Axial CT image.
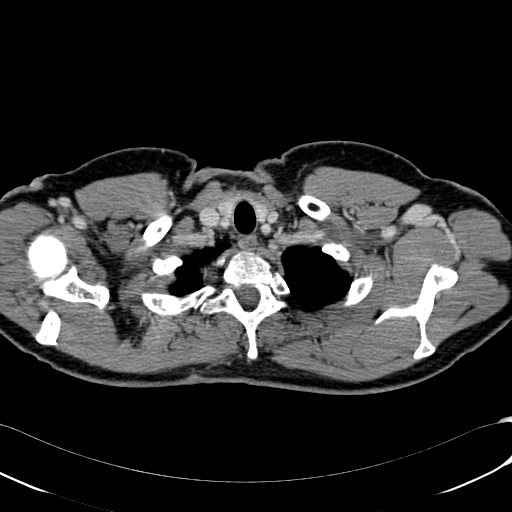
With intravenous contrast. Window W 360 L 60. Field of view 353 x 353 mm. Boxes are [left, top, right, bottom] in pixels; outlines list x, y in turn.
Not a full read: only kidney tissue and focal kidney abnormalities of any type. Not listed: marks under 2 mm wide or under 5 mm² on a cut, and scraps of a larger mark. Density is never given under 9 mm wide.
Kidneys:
The slice lies above the level of the kidneys, by about 25 cm; no kidney tissue is cut.